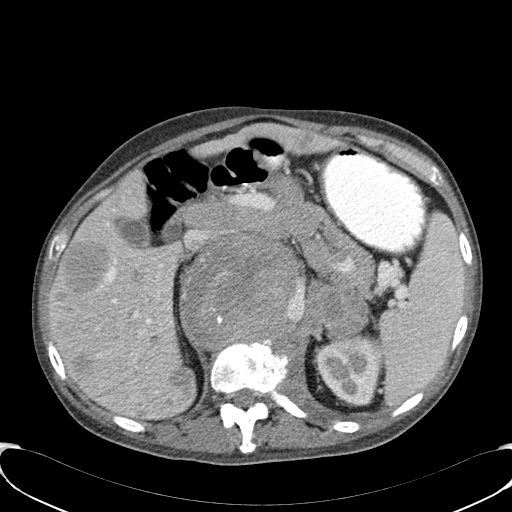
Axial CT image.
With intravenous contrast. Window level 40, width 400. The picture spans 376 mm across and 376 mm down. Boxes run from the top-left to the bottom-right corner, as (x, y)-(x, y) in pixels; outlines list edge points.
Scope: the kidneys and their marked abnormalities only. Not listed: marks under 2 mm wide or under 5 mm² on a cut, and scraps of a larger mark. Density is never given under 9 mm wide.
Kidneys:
This cut lies at the very end of the right kidney. Left kidney tissue: outline (354, 339) (371, 340) (378, 351) (380, 361) (379, 376) (373, 398) (365, 404) (350, 402) (335, 393) (322, 377) (318, 365) (318, 355) (323, 348) (330, 345) (342, 344); the slice crosses its upper third.
No focal abnormality is marked in the left kidney on this image.